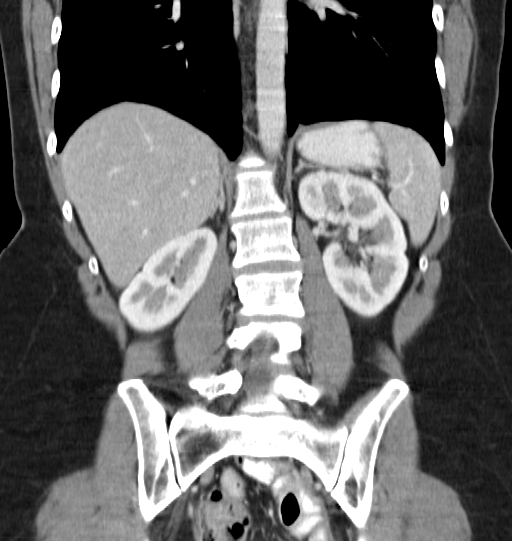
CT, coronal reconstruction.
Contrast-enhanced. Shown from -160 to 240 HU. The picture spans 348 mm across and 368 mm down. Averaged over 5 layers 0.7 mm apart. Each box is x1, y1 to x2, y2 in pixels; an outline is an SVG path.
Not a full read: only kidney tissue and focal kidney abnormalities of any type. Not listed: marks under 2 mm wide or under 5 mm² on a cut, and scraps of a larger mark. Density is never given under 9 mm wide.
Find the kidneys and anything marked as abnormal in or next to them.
Right kidney x1=117 y1=225 x2=219 y2=334. The left renal parenchyma is at x1=297 y1=170 x2=411 y2=318.
No focal abnormality is marked in either kidney on this image.